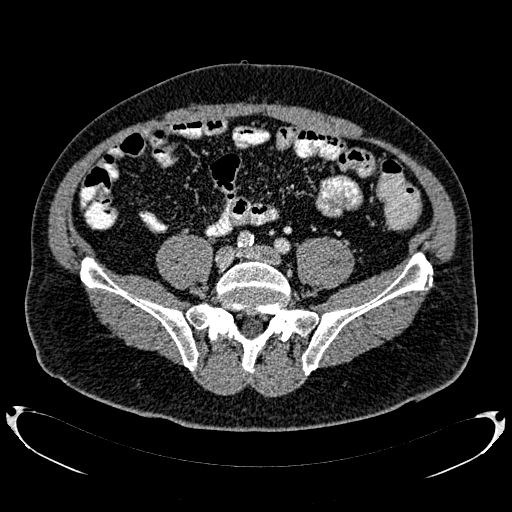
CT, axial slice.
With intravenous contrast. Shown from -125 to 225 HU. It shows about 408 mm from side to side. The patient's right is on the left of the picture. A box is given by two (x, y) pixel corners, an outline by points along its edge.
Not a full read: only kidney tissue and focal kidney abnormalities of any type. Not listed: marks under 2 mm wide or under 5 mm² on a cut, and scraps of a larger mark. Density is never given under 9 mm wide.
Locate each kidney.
The slice lies below the level of the kidneys, by less than 3 cm; no kidney tissue is cut.
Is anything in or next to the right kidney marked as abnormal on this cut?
No.
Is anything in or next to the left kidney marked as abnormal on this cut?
No.